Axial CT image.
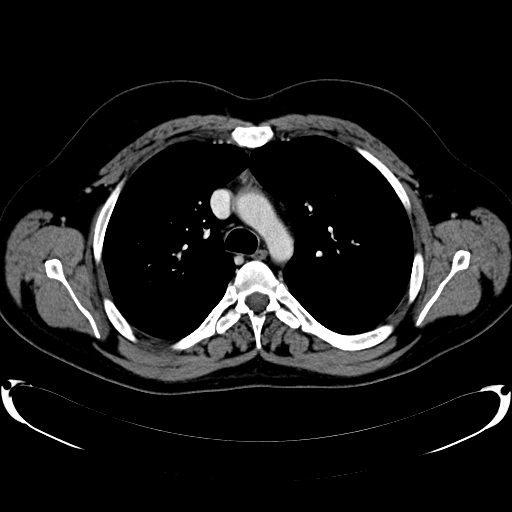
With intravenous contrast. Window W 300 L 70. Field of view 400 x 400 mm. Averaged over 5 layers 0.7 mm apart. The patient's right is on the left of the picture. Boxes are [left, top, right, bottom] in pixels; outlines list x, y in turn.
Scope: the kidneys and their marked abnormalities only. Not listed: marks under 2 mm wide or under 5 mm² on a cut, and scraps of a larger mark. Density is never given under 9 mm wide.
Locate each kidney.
The slice lies above the level of the kidneys, by about 20 cm; no kidney tissue is cut.
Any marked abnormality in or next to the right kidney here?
No.
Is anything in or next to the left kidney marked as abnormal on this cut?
No.